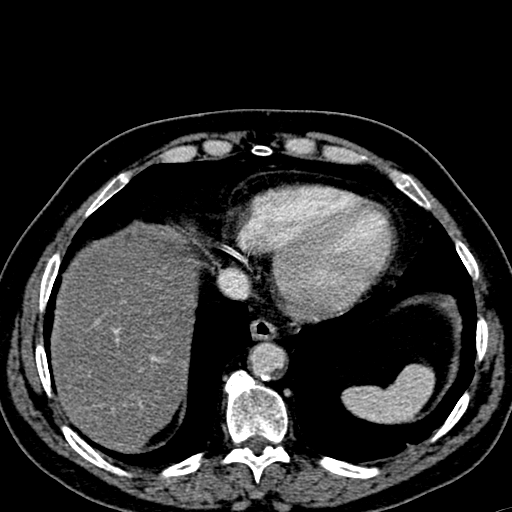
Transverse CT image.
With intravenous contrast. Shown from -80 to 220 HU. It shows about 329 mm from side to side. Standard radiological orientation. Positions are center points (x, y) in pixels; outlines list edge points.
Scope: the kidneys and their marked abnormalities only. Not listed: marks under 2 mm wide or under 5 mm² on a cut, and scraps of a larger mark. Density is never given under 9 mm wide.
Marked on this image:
This slice is about 4 cm above the level of the kidneys and shows no kidney.